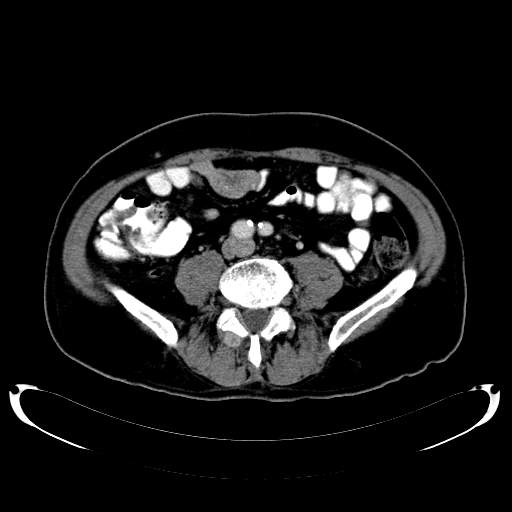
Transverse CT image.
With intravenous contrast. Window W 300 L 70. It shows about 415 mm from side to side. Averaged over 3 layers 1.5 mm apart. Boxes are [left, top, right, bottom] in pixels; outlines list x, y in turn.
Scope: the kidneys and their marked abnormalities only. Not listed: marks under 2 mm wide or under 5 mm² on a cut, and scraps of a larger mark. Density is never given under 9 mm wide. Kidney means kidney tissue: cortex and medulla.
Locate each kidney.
The slice lies below the level of the kidneys, by roughly 4 cm; no kidney tissue is cut.
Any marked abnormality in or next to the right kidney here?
No.
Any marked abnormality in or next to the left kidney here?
No.